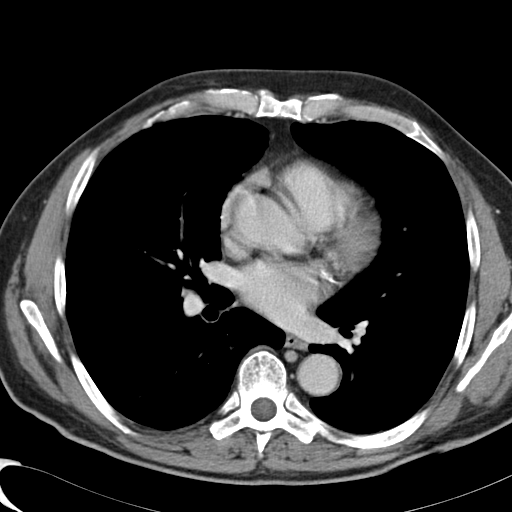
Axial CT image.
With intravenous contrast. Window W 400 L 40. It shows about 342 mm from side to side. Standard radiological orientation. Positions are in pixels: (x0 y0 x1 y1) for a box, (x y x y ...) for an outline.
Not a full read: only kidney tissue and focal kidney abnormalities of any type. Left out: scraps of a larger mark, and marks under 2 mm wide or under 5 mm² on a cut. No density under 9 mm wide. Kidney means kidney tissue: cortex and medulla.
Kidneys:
This slice is roughly 12 cm above the level of the kidneys and shows no kidney.